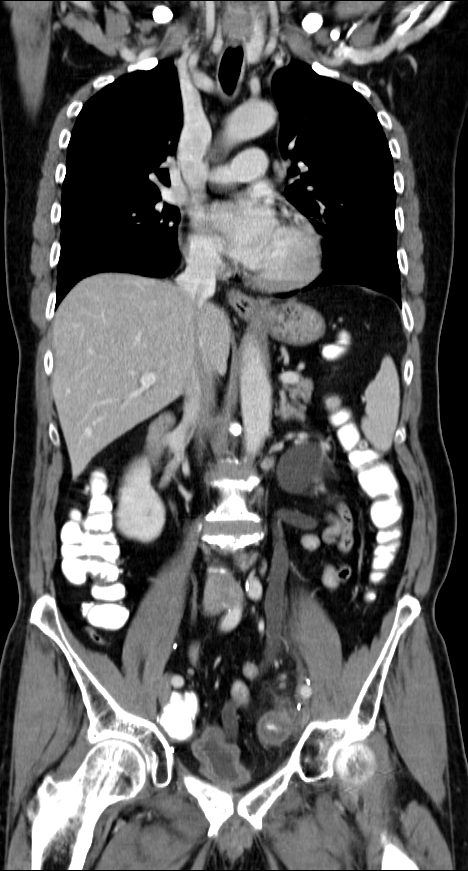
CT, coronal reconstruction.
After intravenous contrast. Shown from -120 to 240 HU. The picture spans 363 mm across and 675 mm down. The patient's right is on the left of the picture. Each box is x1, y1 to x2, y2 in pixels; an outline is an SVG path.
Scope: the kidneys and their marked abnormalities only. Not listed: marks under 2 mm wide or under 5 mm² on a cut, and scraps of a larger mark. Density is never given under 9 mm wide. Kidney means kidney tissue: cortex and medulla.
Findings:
Right kidney tissue: outline M138 460H143L148 464L150 471L151 486L162 500L164 507L165 517L161 531L151 541H143L136 538L126 537L117 528V513L121 486L128 469L134 462Z. The left kidney is not seen on this cut.
The right kidney shows no marked focal lesion here.